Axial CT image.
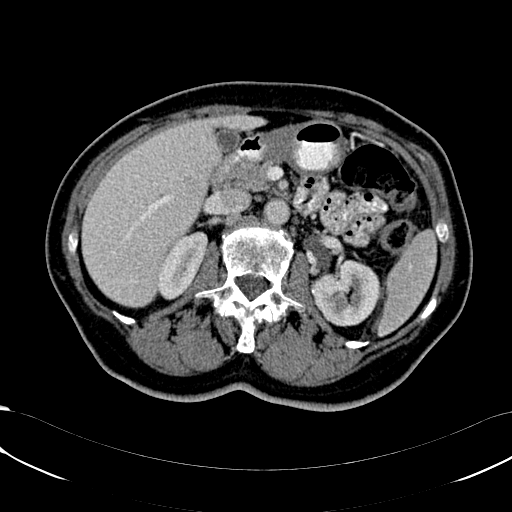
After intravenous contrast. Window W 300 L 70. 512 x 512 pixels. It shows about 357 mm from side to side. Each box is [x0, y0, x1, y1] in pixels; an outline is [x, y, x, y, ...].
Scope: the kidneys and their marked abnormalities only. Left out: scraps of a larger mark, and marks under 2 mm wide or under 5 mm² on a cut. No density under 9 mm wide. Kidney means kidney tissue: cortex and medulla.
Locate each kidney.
Right kidney tissue: [156, 230, 210, 302], cut through its upper pole. The left renal parenchyma is at [312, 259, 382, 328], at the level of its upper pole.
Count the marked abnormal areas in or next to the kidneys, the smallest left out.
None.
No focal abnormality is marked in either kidney on this image.